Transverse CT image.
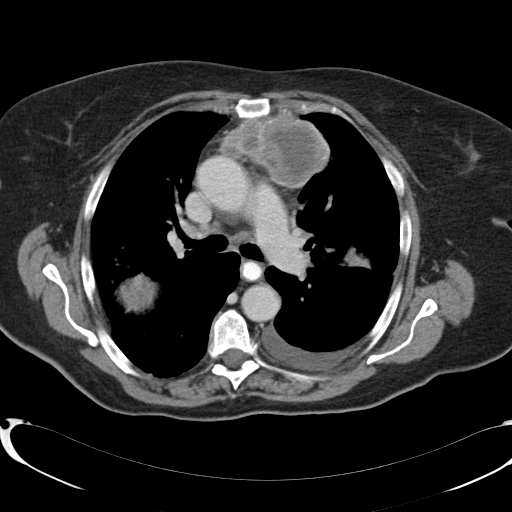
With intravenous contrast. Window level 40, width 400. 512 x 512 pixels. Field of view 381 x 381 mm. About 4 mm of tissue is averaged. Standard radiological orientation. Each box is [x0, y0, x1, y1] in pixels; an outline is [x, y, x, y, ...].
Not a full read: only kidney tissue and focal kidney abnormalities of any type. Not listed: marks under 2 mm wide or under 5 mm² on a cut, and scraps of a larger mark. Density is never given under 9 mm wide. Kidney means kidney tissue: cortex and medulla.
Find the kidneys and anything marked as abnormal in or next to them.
No kidney is on this slice, which lies roughly 15 cm above the level of the kidneys.